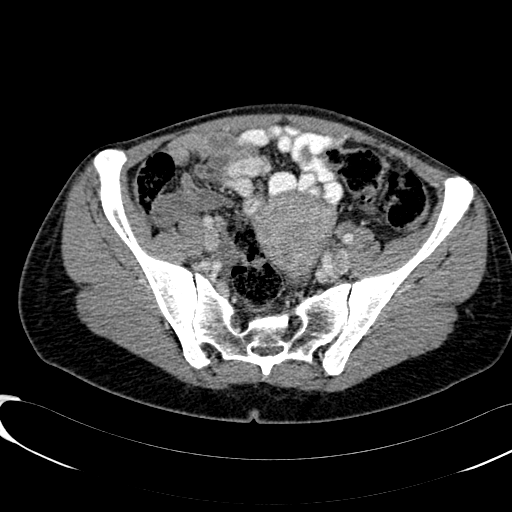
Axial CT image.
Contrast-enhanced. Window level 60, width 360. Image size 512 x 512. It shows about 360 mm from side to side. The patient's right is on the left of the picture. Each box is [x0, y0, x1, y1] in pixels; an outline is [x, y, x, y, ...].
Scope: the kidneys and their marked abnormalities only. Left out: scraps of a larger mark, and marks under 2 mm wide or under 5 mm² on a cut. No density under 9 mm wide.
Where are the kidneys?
The slice lies below the level of the kidneys, by roughly 8 cm; no kidney tissue is cut.
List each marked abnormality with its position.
None.